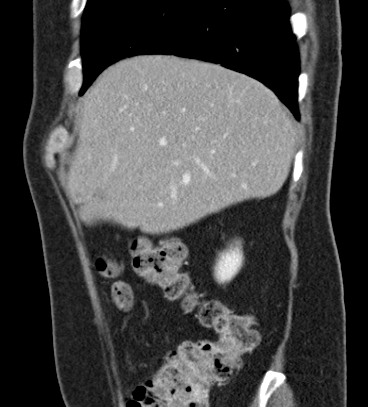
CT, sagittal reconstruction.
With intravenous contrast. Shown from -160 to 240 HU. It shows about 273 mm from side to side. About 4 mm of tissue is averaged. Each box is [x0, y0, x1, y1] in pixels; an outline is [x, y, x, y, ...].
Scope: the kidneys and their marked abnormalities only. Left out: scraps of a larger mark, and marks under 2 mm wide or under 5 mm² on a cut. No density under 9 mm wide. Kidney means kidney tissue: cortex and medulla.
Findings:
Right kidney [214, 242, 244, 284].
No focal abnormality is marked in the right kidney on this image.